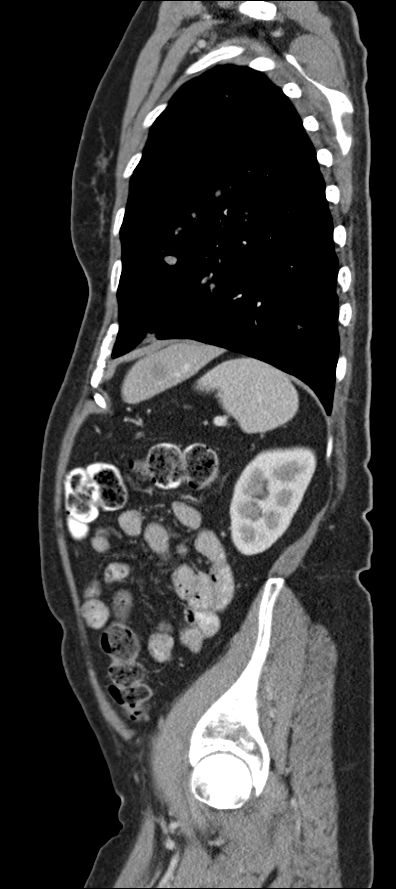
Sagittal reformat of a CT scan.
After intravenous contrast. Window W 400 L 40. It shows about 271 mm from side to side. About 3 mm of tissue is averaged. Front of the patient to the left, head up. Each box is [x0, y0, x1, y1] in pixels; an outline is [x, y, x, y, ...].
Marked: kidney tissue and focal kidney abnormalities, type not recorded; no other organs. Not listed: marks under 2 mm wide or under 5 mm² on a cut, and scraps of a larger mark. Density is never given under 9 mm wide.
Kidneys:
Left kidney [229, 445, 319, 557].
No focal abnormality is marked in the left kidney on this image.